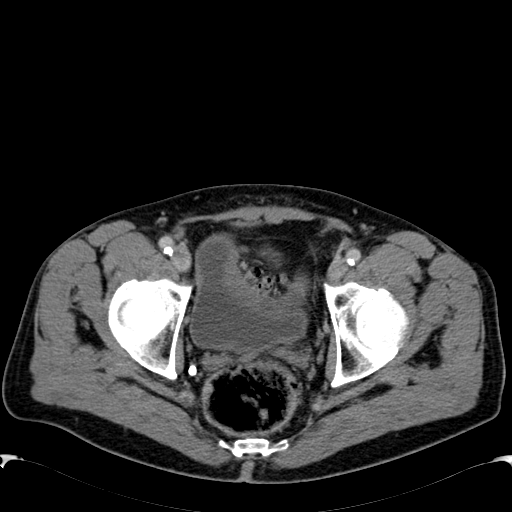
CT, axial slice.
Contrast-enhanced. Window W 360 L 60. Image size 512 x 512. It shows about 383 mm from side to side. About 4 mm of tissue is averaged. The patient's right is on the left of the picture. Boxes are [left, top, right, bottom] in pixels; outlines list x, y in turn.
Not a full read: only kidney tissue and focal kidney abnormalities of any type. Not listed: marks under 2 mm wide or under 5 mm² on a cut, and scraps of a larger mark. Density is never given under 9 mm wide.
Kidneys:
The slice lies below the level of the kidneys, by roughly 16 cm; no kidney tissue is cut.